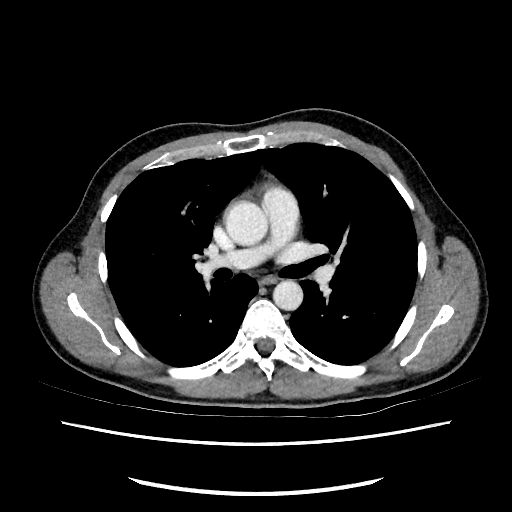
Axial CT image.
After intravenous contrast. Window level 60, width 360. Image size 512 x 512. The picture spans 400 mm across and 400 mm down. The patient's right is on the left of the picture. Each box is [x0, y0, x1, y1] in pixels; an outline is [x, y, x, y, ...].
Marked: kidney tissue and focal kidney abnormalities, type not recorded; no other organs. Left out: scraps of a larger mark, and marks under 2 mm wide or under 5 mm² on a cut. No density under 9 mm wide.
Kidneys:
The slice lies above the level of the kidneys, by about 16 cm; no kidney tissue is cut.